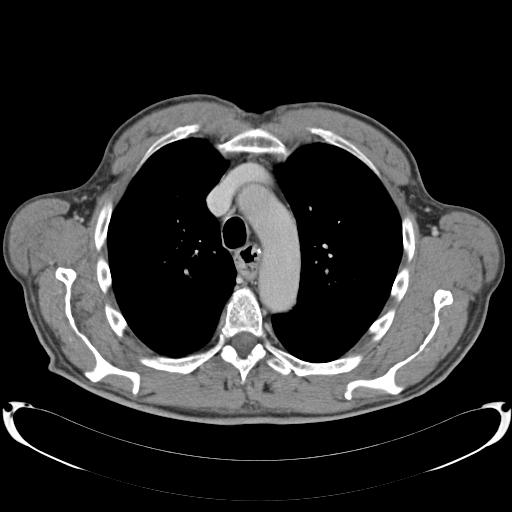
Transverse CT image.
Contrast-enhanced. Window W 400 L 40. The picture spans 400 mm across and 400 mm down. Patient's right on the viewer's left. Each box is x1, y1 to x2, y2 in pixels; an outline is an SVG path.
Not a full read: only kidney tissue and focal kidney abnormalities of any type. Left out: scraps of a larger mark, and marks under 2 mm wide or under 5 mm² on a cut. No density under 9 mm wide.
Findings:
No kidney is on this slice, which lies roughly 15 cm above the level of the kidneys.